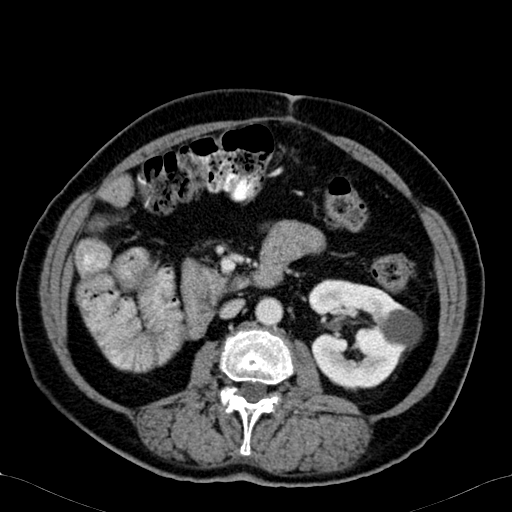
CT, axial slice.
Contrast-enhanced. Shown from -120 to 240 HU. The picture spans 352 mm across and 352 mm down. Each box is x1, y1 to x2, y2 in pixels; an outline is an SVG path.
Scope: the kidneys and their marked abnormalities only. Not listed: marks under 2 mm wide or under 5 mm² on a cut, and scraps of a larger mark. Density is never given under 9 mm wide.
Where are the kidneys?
The right kidney is absent. Left kidney tissue: outline M330 280H344L380 289L387 293L396 303L402 308L390 312L386 318L384 317L380 321V330L383 333L385 339L392 344L402 345L404 346V349L392 373L375 387L340 386L330 380L321 371L313 357V342L321 336L329 335L336 338L344 339L346 341L347 350L344 354V357L346 359L353 361H363L365 359V357L357 347V335L362 329H369L374 325L373 320L369 314L364 311L343 306L339 308H334V310L329 311L328 313L320 314L317 313L310 306V295L313 290L319 284Z, at the level of its middle third.
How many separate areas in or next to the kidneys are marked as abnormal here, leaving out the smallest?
One.
Focal lesion of the left kidney, lateral part, 30 mm, outline M404 307L421 317L423 321L422 334L417 344L411 348H404L401 345L391 344L387 342L380 331V320L383 317L385 318L389 312L395 309H402Z; mean about 10 HU, hypodense to the adjacent parenchyma (180 HU).